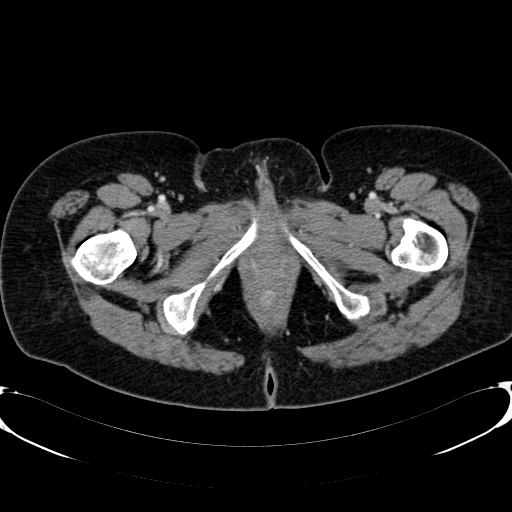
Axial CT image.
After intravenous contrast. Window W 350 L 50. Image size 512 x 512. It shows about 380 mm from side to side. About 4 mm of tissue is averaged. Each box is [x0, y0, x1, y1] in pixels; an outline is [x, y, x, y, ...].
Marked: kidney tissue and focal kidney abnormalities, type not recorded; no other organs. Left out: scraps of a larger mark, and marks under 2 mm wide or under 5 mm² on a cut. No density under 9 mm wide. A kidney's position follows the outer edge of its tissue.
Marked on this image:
This slice is about 20 cm below the level of the kidney and shows no kidney.